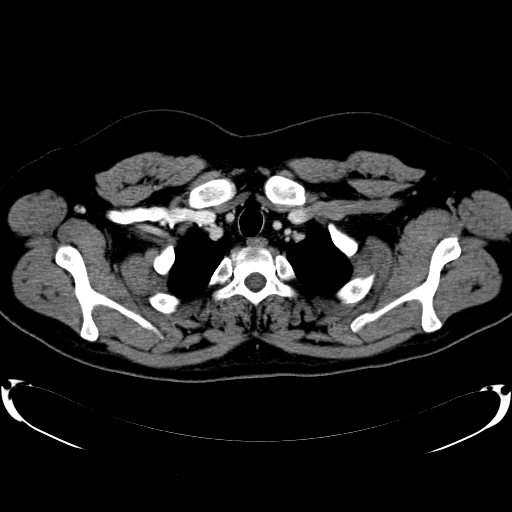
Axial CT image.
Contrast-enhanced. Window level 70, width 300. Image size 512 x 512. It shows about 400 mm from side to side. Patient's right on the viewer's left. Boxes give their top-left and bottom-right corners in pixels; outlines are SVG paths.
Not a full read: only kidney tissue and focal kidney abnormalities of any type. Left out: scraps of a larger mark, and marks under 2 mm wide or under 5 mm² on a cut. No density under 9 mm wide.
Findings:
This slice is roughly 26 cm above the level of the kidneys and shows no kidney.